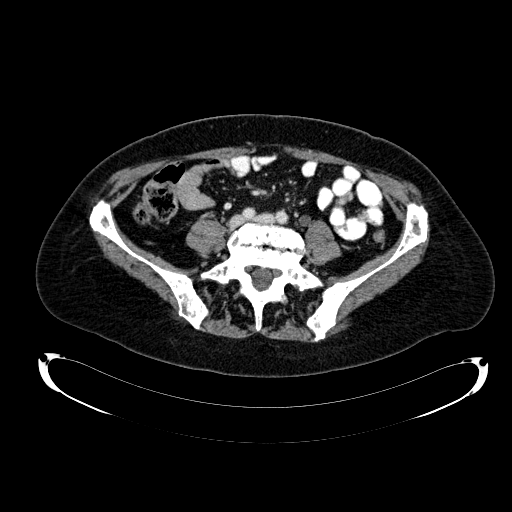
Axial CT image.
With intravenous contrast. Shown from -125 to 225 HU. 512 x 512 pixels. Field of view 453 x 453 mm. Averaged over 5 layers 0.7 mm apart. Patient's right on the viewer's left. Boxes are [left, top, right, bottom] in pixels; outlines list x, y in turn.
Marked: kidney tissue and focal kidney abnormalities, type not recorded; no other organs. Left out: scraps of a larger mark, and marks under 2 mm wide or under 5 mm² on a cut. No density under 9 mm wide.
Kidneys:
No kidney is on this slice, which lies roughly 3 cm below the level of the kidneys.